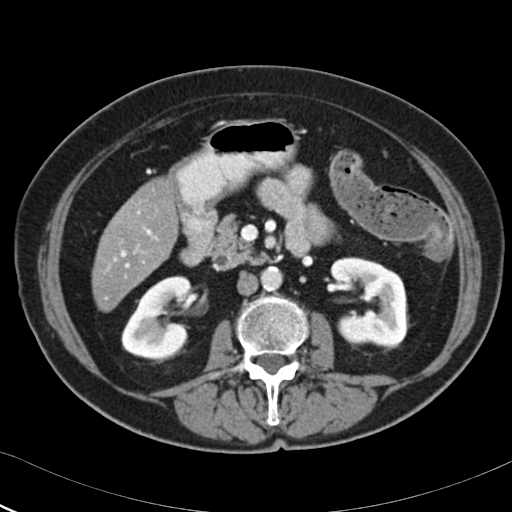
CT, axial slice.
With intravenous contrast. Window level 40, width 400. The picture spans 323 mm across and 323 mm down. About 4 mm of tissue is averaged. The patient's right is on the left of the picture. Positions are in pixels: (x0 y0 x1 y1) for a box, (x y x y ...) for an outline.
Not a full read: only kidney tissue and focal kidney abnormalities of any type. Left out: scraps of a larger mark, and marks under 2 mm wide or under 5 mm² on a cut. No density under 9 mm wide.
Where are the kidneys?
Right kidney tissue: outline (174 277 184 277 189 280 190 288 186 297 182 299 178 299 175 296 172 298 170 303 168 303 163 308 165 312 157 316 156 318 157 323 161 328 171 323 181 325 186 330 187 333 184 344 176 353 163 358 145 357 130 352 123 347 122 335 132 316 139 308 140 301 154 286 166 278), at the level of its interpolar region. Left kidney tissue: outline (344 259 359 259 378 264 394 273 402 282 404 293 406 295 406 331 402 342 400 341 393 345 377 344 372 340 366 342 352 342 342 335 340 331 340 324 343 319 360 319 365 317 368 311 373 311 376 315 378 315 381 312 383 305 380 300 380 297 368 291 359 278 356 280 352 279 349 282 342 279 338 280 333 276 332 268 334 264), cut through its interpolar region.
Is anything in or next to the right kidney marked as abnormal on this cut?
No. No focal abnormality is marked in the right kidney on this image.
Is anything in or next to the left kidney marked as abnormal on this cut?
No. No abnormality is recorded in the left kidney on this cut.